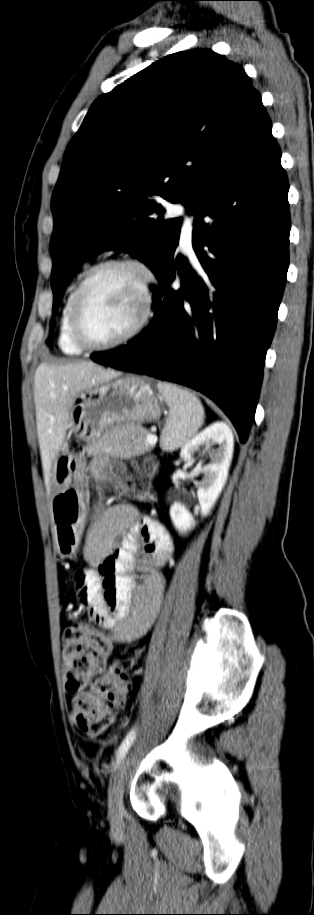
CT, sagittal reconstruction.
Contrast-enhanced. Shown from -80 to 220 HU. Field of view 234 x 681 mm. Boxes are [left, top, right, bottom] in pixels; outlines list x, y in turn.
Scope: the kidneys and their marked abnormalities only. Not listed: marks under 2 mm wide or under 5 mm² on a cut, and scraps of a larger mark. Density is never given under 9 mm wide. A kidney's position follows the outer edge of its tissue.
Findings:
Left kidney tissue: in two parts, outline [175, 502, 183, 503, 194, 516, 196, 522, 194, 527, 186, 534, 180, 534, 172, 523, 172, 520, 170, 516, 170, 510, 172, 505] and outline [215, 421, 225, 421, 230, 425, 234, 434, 234, 449, 228, 478, 222, 493, 210, 513, 203, 517, 200, 516, 200, 507, 197, 499, 197, 482, 202, 477, 202, 469, 208, 460, 201, 452, 198, 452, 193, 460, 183, 460, 180, 457, 180, 450, 194, 434, 204, 429].
The left kidney shows no marked focal abnormality here.